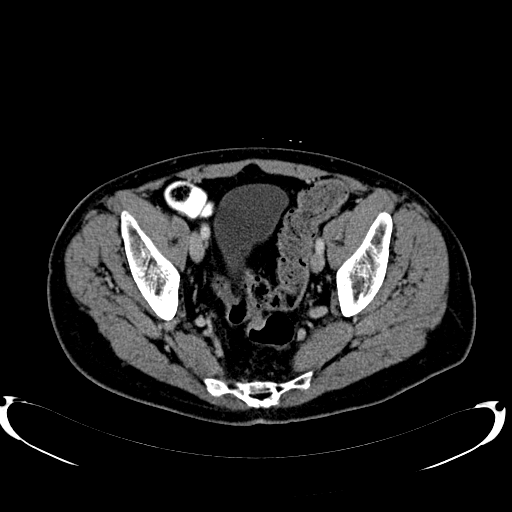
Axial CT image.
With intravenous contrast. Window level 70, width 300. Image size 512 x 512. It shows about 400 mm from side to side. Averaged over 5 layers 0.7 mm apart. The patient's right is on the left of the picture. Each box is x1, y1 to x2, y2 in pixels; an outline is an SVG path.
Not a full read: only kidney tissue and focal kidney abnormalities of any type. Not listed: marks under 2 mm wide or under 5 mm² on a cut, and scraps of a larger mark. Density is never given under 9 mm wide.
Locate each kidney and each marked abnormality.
No kidney is on this slice, which lies about 12 cm below the level of the kidneys.